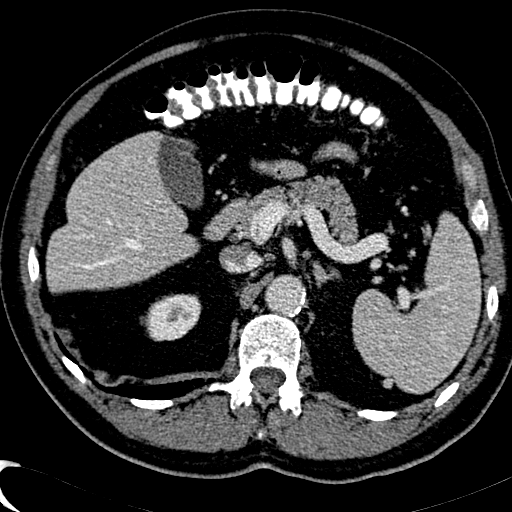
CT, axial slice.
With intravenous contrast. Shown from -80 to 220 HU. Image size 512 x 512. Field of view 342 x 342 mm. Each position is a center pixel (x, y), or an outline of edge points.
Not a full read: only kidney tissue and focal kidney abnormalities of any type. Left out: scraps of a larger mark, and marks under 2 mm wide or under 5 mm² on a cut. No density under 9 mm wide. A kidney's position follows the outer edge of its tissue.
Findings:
Right kidney tissue: outline (174, 295) (190, 295) (196, 296) (199, 299) (199, 303) (201, 304) (201, 313) (199, 314) (198, 322) (186, 334) (182, 335) (181, 337) (173, 338) (172, 340) (168, 340) (167, 338) (166, 338) (165, 340) (154, 340) (151, 337) (150, 333) (148, 332) (147, 326) (145, 325) (145, 316) (150, 310) (151, 305) (155, 304) (157, 301) (161, 301) (166, 296), cut through its upper third. This cut lies at the very end of the left kidney.
The right kidney shows no marked focal abnormality here.